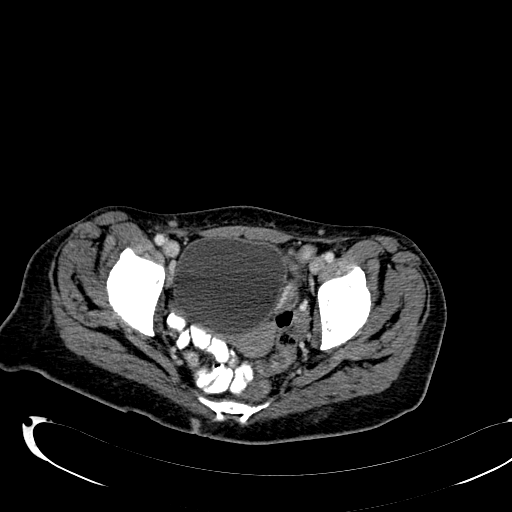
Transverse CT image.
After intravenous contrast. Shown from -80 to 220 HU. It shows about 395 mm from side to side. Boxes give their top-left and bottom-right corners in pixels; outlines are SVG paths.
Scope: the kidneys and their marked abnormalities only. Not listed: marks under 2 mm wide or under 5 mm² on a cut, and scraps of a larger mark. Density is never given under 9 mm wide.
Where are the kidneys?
This slice is roughly 11 cm below the level of the kidneys and shows no kidney.
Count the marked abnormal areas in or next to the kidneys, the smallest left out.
None.